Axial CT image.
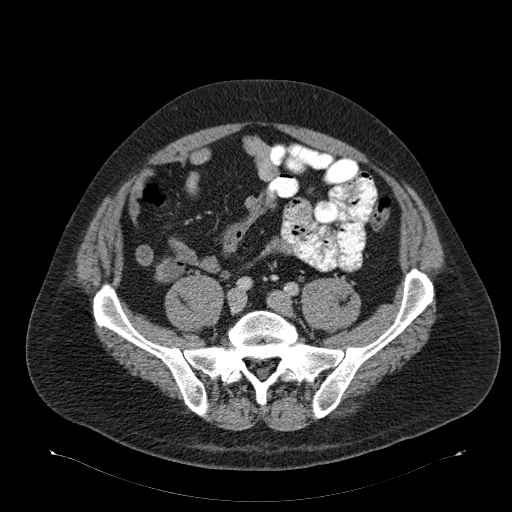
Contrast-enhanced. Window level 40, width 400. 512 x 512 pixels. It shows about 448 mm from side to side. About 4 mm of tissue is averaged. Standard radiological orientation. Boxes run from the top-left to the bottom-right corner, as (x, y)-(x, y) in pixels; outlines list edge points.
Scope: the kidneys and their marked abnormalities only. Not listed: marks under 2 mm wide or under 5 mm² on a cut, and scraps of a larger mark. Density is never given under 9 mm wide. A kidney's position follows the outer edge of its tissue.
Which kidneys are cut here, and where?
No kidney is on this slice, which lies about 8 cm below the level of the kidneys.
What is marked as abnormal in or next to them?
None.